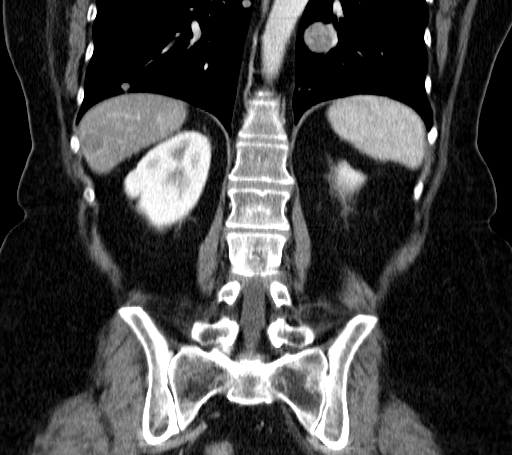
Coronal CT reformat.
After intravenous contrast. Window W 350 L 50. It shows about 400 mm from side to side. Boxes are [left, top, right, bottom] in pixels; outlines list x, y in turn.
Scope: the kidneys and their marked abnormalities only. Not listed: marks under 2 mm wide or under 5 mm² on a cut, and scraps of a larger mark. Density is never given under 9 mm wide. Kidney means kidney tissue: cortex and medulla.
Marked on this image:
Right kidney [123, 130, 213, 232]. Left kidney tissue: [335, 161, 367, 196].
No focal abnormality is marked in either kidney on this image.